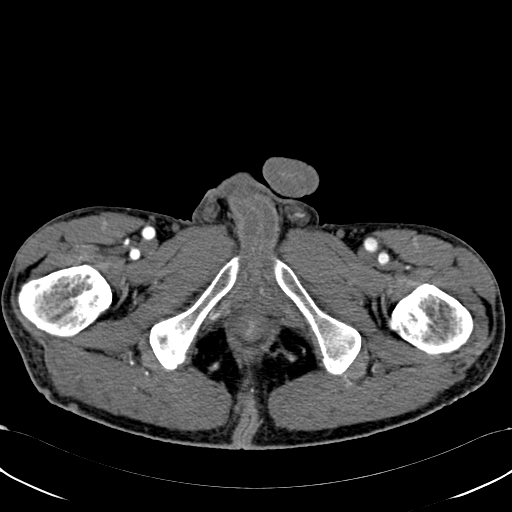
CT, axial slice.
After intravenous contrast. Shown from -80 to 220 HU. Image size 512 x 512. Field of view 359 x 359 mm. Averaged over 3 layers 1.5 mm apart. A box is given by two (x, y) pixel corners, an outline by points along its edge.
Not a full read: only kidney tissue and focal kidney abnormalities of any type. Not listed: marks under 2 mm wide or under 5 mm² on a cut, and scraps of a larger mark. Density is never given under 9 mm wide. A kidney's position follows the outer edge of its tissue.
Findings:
The slice lies below the level of the kidney, by about 21 cm; no kidney tissue is cut.